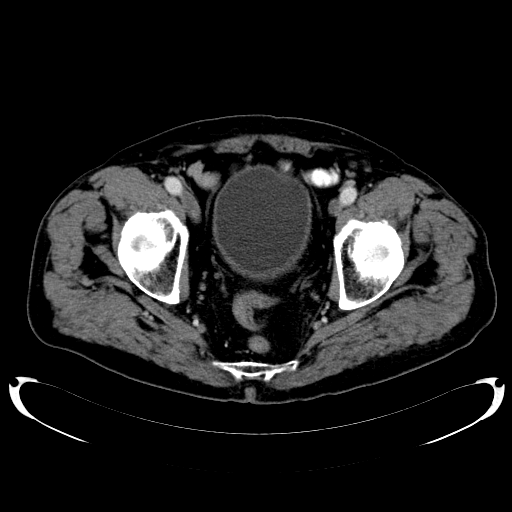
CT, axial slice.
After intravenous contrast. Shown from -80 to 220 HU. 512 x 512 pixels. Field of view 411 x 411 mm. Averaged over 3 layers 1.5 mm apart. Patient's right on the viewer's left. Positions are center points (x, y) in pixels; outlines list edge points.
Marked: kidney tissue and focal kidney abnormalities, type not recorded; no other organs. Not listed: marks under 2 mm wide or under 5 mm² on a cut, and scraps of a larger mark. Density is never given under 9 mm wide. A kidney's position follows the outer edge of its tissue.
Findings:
This slice is roughly 12 cm below the level of the kidneys and shows no kidney.